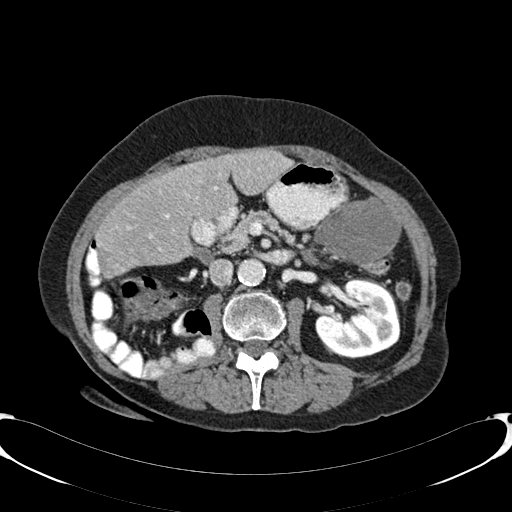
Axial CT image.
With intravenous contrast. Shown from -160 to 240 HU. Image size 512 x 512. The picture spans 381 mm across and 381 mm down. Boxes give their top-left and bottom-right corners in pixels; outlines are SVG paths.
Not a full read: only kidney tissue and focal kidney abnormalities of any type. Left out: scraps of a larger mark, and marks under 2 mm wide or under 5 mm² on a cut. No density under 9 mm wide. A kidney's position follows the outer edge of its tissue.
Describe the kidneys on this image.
The right kidney is absent. Left kidney tissue: outline M352 280L372 282L373 284L382 286L391 294L392 299L394 300L396 312L398 313L400 333L396 343L393 344L391 347L384 349L383 351L373 353L372 355L368 356L348 357L339 355L338 353L333 352L330 348H328L317 333L316 323L318 317L328 316L336 318L341 323H347L348 321L350 323L352 317L359 316L364 311L366 306L359 305V302L354 298L349 297L347 291L345 290V285L347 284V282Z; the slice crosses its mid portion.
The left kidney shows no marked abnormality here.